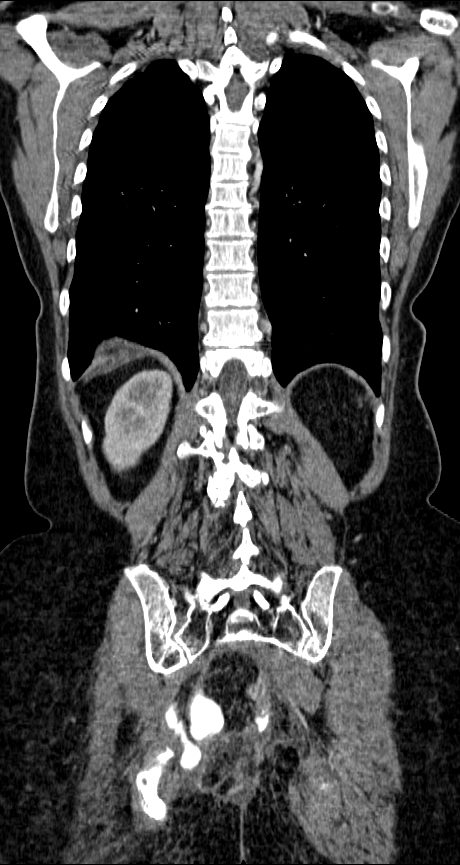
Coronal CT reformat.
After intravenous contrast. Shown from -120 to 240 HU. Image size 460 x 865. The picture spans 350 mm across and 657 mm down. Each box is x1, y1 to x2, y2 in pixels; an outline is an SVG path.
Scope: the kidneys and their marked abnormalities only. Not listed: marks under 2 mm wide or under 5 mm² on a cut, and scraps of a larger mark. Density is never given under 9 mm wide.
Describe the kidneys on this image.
Right kidney tissue: outline M151 369H158L162 371L171 382V395L169 400L166 424L163 432L159 435L155 444L151 446L140 457L139 462L135 466L132 468H115L107 458L102 446L106 433L108 409L118 391L127 381L138 373L142 371H149Z. The left kidney is not seen on this cut.
No focal abnormality is recorded in the right kidney on this cut.